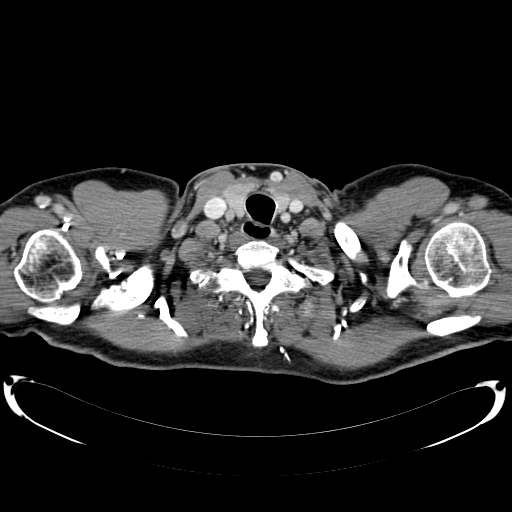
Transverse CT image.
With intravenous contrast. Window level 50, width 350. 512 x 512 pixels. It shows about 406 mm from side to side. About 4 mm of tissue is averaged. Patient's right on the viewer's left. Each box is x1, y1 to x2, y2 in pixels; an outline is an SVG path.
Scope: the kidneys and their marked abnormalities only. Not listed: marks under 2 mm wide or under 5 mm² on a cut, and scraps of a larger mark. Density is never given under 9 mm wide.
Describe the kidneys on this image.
No kidney is on this slice, which lies roughly 31 cm above the level of the kidneys.